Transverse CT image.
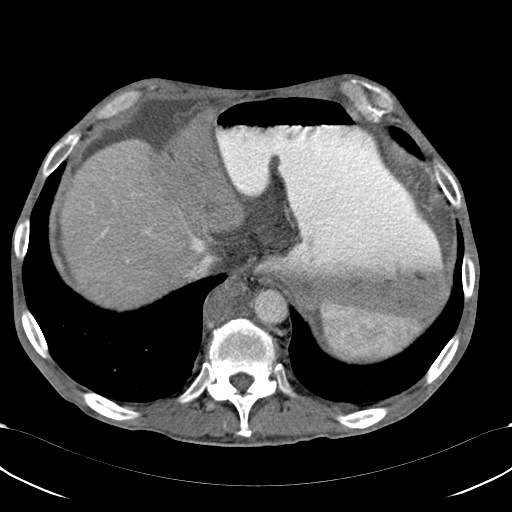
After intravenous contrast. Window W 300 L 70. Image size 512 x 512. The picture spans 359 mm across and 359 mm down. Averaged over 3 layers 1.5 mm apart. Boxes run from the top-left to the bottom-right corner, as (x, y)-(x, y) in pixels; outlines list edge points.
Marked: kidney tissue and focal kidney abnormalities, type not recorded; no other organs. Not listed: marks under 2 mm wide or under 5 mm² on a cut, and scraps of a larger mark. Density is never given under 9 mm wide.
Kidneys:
The slice lies above the level of the kidney, by about 7 cm; no kidney tissue is cut.